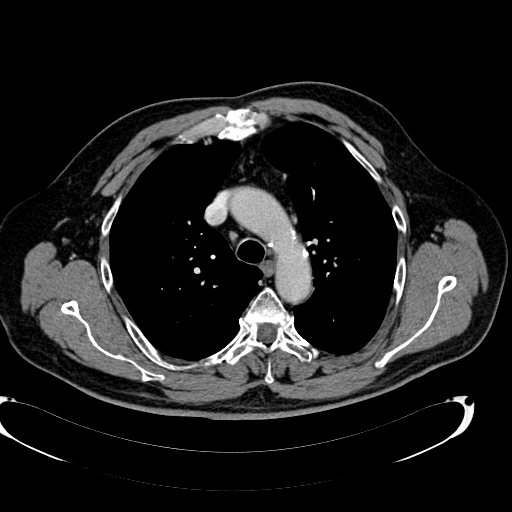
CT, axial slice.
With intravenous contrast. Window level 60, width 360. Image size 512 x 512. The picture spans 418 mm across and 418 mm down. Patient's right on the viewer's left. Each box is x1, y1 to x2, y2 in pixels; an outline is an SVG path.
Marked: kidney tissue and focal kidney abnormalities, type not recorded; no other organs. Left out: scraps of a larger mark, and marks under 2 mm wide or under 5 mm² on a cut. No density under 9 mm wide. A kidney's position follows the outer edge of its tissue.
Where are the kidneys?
No kidney is on this slice, which lies roughly 20 cm above the level of the kidneys.
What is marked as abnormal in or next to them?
None.